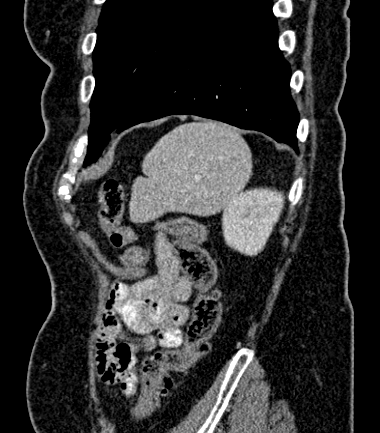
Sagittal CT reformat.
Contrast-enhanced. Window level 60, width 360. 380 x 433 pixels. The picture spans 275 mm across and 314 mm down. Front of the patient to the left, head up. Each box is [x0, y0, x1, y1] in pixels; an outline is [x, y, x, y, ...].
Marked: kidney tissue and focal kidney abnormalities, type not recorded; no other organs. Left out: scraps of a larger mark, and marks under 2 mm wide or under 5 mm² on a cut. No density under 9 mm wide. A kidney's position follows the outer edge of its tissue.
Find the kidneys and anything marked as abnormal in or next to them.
Left kidney [219, 186, 288, 257].
The left kidney shows no marked focal lesion here.